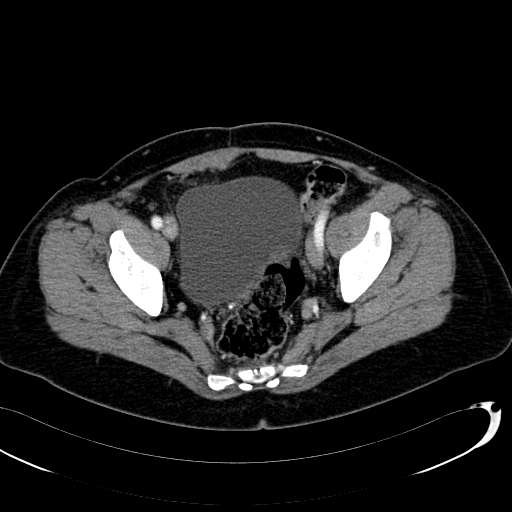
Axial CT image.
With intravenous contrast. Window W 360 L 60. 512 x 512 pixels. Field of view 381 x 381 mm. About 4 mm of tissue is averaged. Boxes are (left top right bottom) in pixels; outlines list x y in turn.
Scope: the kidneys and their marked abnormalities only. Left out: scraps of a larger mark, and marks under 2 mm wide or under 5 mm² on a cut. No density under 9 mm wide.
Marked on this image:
No kidney is on this slice, which lies about 11 cm below the level of the kidneys.